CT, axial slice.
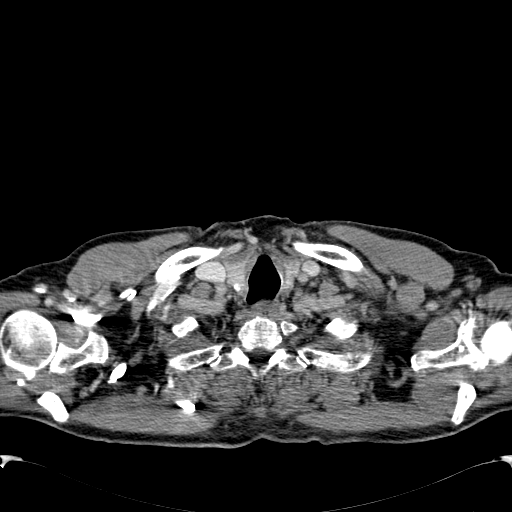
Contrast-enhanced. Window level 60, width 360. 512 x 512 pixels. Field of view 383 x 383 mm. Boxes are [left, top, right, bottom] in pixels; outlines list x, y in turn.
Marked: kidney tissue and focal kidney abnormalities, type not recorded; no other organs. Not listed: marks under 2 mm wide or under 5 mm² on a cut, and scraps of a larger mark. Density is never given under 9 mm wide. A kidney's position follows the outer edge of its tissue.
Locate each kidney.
No kidney is on this slice, which lies roughly 25 cm above the level of the kidneys.
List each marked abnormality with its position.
None.